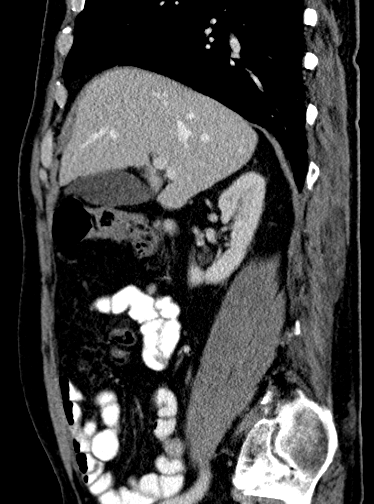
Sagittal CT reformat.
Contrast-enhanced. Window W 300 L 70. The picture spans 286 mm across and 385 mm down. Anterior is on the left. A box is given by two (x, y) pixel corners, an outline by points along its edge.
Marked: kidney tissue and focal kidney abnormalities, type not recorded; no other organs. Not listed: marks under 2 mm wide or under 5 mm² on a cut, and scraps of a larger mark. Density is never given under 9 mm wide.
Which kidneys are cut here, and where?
Right kidney tissue: outline (247, 171) (257, 172) (264, 179) (265, 184) (263, 210) (260, 216) (258, 226) (244, 255) (244, 258) (234, 272) (223, 281) (217, 283) (206, 281) (194, 286) (190, 282) (191, 267) (195, 265) (203, 271) (206, 270) (217, 259) (218, 256) (226, 250) (229, 245) (233, 219) (232, 218) (228, 223) (223, 223) (222, 212) (219, 205) (220, 197) (224, 190) (227, 189) (243, 173).
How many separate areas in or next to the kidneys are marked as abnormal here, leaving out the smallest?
None.
The right kidney shows no marked abnormality here.